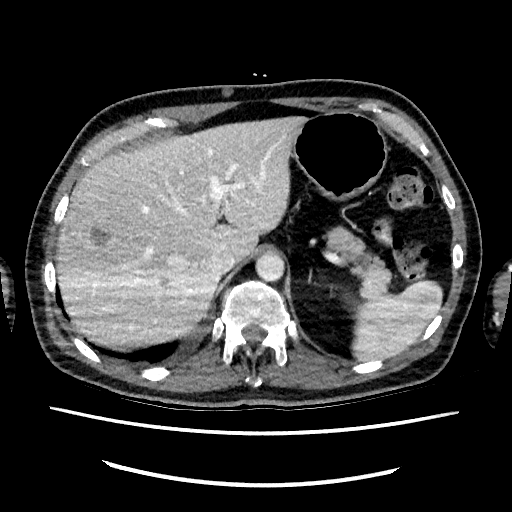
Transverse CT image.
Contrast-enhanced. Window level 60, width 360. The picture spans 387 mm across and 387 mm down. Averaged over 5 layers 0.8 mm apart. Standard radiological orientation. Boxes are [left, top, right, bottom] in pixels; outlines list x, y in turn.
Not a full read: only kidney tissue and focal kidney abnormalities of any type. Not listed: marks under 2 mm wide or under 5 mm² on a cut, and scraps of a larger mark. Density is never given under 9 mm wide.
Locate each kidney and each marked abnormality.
This slice is less than 3 cm above the level of the kidney and shows no kidney.